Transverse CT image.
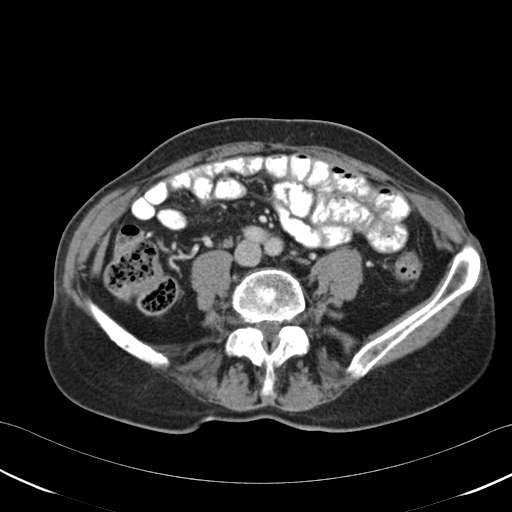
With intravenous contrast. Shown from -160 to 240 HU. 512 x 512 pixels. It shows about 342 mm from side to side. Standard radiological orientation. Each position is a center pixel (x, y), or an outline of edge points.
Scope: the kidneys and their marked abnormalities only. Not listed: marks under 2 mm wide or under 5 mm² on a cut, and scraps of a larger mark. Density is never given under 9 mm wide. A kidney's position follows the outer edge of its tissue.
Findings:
The slice lies below the level of the kidneys, by less than 3 cm; no kidney tissue is cut.